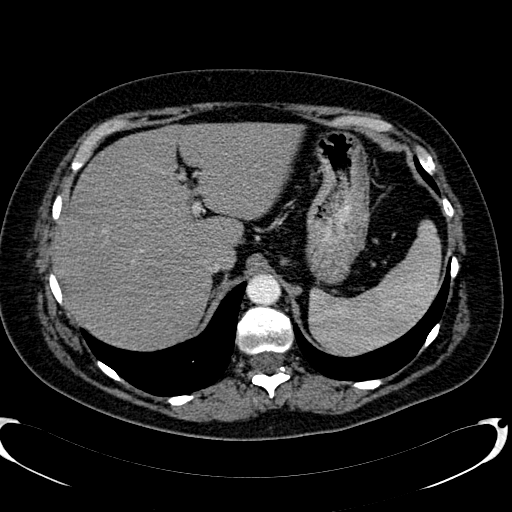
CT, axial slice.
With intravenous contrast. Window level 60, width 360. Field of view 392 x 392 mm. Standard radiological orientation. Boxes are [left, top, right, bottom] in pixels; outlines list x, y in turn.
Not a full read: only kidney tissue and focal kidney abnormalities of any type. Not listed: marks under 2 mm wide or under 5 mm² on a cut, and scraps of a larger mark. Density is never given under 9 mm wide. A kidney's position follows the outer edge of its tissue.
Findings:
The slice lies above the level of the kidneys, by roughly 3 cm; no kidney tissue is cut.